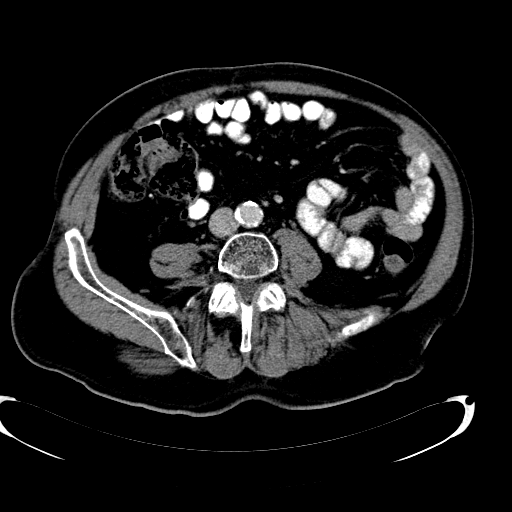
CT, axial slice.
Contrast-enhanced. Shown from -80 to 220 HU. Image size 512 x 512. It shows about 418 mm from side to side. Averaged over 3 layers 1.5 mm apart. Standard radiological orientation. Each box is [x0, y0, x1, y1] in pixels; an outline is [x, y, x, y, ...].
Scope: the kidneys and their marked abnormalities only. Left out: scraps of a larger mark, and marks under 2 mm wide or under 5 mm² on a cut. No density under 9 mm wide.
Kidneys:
The slice lies below the level of the kidneys, by roughly 3 cm; no kidney tissue is cut.